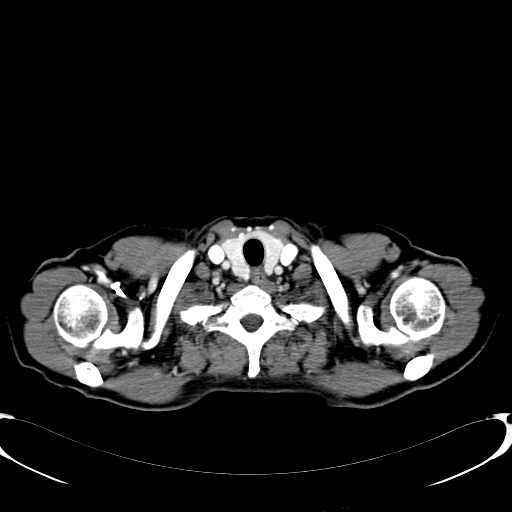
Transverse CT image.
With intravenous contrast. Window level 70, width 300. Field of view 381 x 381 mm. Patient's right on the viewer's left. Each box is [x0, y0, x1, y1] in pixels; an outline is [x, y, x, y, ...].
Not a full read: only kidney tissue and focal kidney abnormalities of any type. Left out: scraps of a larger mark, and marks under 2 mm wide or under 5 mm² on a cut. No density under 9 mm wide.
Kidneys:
This slice is about 28 cm above the level of the kidneys and shows no kidney.